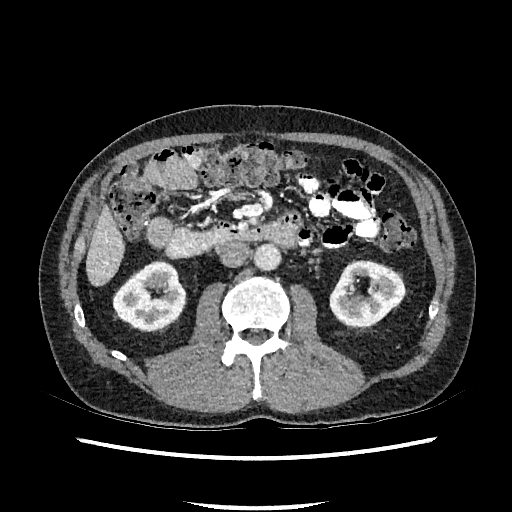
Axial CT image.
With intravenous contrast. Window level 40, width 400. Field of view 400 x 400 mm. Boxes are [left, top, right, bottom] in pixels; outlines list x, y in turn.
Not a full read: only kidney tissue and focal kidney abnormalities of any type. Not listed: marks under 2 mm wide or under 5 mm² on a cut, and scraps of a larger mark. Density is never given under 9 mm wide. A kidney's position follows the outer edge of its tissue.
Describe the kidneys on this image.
Right kidney tissue: outline [154, 262, 168, 263, 177, 271, 178, 281, 182, 285, 183, 290, 185, 290, 186, 301, 178, 319, 174, 321, 172, 324, 167, 325, 163, 329, 156, 330, 155, 332, 145, 332, 144, 330, 134, 328, 131, 324, 120, 319, 116, 314, 114, 308, 114, 297, 119, 289, 129, 279, 137, 273, 139, 273, 147, 265, 153, 264]. Left kidney tissue: outline [353, 261, 372, 261, 376, 262, 377, 264, 383, 265, 386, 268, 389, 268, 393, 270, 395, 273, 397, 273, 399, 277, 402, 279, 404, 285, 404, 297, 401, 303, 397, 307, 393, 308, 378, 323, 370, 326, 369, 328, 353, 328, 352, 326, 344, 324, 334, 315, 332, 308, 330, 307, 330, 296, 332, 295, 335, 287, 337, 286, 340, 276, 342, 275, 344, 269].
No focal abnormality is marked in either kidney on this image.